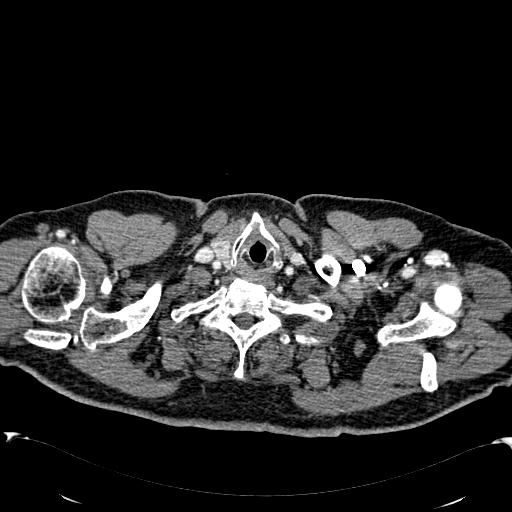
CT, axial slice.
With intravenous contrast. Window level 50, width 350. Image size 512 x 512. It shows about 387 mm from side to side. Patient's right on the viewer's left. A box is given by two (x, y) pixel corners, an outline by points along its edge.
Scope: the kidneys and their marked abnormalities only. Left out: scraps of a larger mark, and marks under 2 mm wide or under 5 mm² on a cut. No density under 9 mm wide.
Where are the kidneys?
This slice is roughly 26 cm above the level of the kidneys and shows no kidney.
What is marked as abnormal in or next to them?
None.